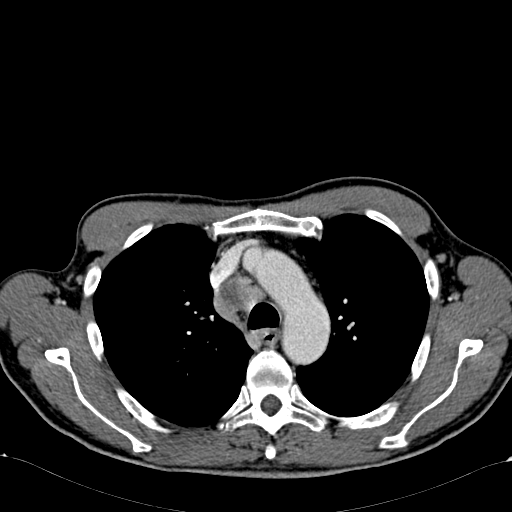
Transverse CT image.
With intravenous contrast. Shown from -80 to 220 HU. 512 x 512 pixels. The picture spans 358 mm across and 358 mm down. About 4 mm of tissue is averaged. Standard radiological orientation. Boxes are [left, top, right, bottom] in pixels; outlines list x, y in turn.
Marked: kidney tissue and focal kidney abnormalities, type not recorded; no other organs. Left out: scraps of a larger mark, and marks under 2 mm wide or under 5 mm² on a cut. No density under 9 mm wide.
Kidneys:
The slice lies above the level of the kidney, by roughly 20 cm; no kidney tissue is cut.